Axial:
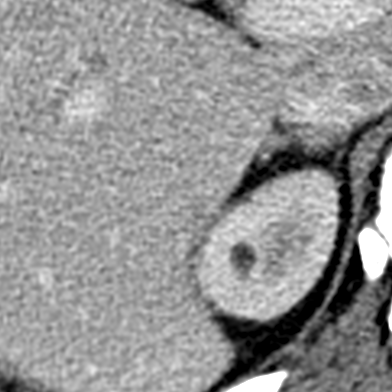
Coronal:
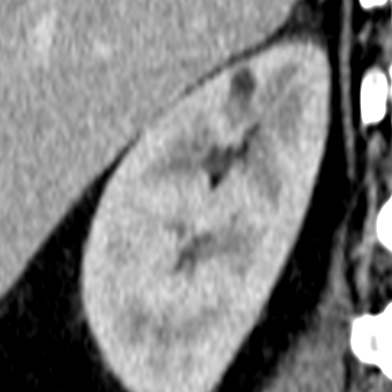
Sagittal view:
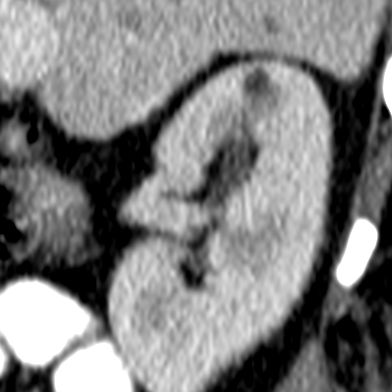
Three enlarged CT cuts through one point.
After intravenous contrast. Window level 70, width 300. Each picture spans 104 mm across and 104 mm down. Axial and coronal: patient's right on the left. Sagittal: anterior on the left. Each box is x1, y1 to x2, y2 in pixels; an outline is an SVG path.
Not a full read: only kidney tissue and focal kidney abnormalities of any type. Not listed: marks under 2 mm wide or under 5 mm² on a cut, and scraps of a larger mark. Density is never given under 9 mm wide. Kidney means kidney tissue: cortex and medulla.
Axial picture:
Right kidney x1=191 y1=170 x2=341 y2=323, at the level of its upper pole.
| Finding and side | Description | Size on this cut | Attenuation | Position |
|---|---|---|---|---|
| abnormality, right kidney | - | 9 by 8 mm | - | x1=225 y1=237 x2=258 y2=273 |
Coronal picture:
Right kidney x1=77 y1=35 x2=333 y2=391.
| Finding and side | Description | Size on this cut | Attenuation | Position |
|---|---|---|---|---|
| abnormality, right kidney | upper pole | 9 by 7 mm | - | x1=227 y1=65 x2=258 y2=103 |
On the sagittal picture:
Right kidney tissue: x1=106 y1=54 x2=332 y2=391.
| Finding and side | Description | Size on this cut | Attenuation | Position |
|---|---|---|---|---|
| abnormality, right kidney | upper pole | 10 by 8 mm | - | x1=239 y1=66 x2=276 y2=103 |
Axial x1=225 y1=237 x2=258 y2=273, coronal x1=227 y1=65 x2=258 y2=103 and sagittal x1=239 y1=66 x2=276 y2=103 show the same abnormality: right kidney, upper pole, 8 mm wide, 9 mm deep and 9 mm tall on these cuts.